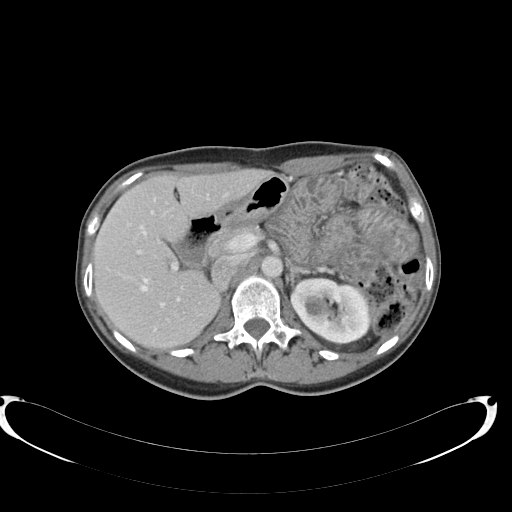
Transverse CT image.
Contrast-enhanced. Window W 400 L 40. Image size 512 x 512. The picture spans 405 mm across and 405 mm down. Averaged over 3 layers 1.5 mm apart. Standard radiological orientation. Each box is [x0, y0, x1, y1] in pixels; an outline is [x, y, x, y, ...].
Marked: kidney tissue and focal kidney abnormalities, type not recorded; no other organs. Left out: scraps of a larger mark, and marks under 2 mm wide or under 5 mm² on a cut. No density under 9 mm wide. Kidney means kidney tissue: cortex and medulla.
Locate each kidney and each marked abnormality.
The right renal fossa holds no kidney. The left renal parenchyma is at [289, 277, 371, 345]; the slice crosses its upper third.
- The left kidney has a lesion of 12 x 10 mm, medial part, at [304, 302, 320, 317]; average density 35 HU, hypodense to the adjacent parenchyma (130 HU).